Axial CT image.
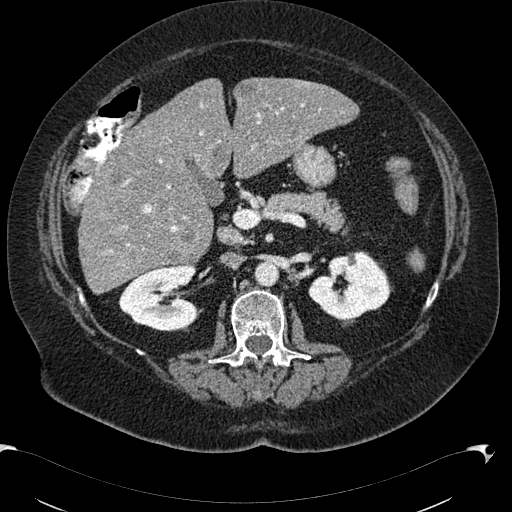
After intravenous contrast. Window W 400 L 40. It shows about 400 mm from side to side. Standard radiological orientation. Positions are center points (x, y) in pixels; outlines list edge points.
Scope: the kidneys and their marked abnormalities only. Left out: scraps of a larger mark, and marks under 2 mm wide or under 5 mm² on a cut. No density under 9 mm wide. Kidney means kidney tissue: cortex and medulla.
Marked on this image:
Right kidney tissue: outline (186, 266) (190, 266) (195, 269) (195, 274) (189, 283) (175, 287) (170, 291) (158, 291) (155, 293) (158, 296) (161, 297) (160, 302) (162, 305) (169, 306) (176, 299) (183, 299) (187, 302) (192, 303) (197, 308) (197, 316) (195, 321) (192, 324) (190, 324) (186, 329) (161, 330) (154, 329) (151, 326) (144, 324) (138, 324) (130, 315) (124, 312) (120, 307) (121, 294) (122, 296) (125, 289) (134, 282) (134, 280) (140, 278) (142, 275) (151, 273) (152, 271) (156, 270); the slice crosses its interpolar region. Left kidney tissue: outline (356, 252) (365, 253) (366, 255) (371, 257) (376, 262) (376, 264) (383, 270) (389, 287) (389, 296) (387, 301) (376, 310) (367, 311) (364, 314) (351, 320) (338, 319) (337, 317) (328, 314) (310, 296) (310, 287) (312, 283) (320, 276) (329, 276) (333, 282) (334, 290) (337, 291) (341, 296) (342, 296) (344, 292) (347, 290) (349, 283) (345, 276) (341, 274) (334, 275) (330, 270) (329, 265) (330, 262) (336, 259) (337, 257) (347, 256) (348, 263) (350, 266) (351, 266) (356, 263) (356, 257) (354, 254), at the level of its interpolar region.
- The left kidney has a focal abnormality of 11 mm, anterior part, at center (351, 259).
The right kidney shows no marked focal abnormality here.